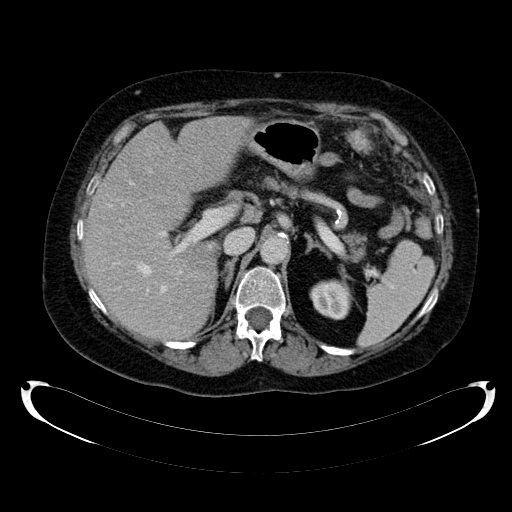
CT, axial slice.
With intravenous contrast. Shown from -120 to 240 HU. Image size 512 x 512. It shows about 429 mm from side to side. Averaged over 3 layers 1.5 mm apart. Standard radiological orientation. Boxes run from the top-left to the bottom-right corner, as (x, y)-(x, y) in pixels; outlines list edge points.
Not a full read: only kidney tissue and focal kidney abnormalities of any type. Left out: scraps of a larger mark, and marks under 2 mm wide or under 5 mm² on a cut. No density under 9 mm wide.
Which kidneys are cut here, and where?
No right kidney on this image. Left kidney tissue: (308, 278)-(353, 321), cut through its upper pole.
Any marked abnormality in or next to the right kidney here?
No.
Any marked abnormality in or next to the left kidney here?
No. No focal abnormality is marked in the left kidney on this image.